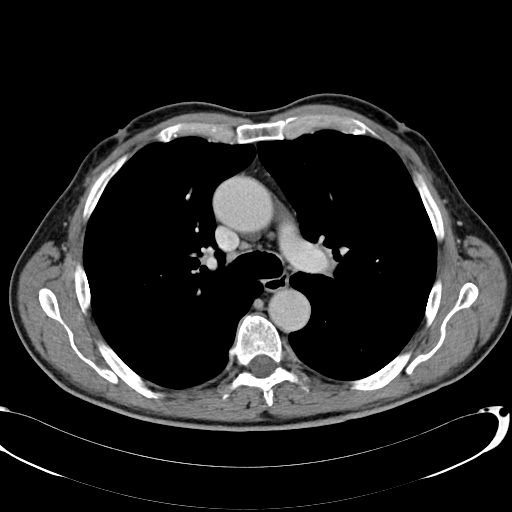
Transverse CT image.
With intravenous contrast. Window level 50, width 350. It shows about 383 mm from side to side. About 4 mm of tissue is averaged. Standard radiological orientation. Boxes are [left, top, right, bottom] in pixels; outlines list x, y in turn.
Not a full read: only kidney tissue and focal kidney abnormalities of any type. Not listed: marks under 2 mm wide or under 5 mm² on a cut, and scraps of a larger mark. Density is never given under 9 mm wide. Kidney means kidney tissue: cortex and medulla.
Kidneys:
The slice lies above the level of the kidneys, by about 19 cm; no kidney tissue is cut.